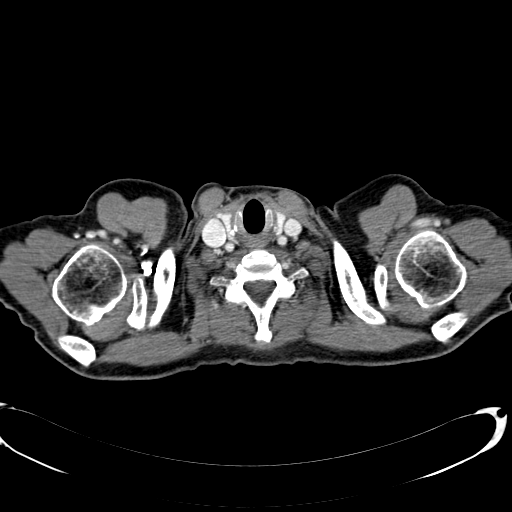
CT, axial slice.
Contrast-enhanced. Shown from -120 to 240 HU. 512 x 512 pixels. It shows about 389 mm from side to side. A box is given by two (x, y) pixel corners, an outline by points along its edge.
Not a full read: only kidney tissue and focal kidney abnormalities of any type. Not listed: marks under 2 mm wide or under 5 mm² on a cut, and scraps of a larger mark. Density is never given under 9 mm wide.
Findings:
This slice is roughly 29 cm above the level of the kidney and shows no kidney.